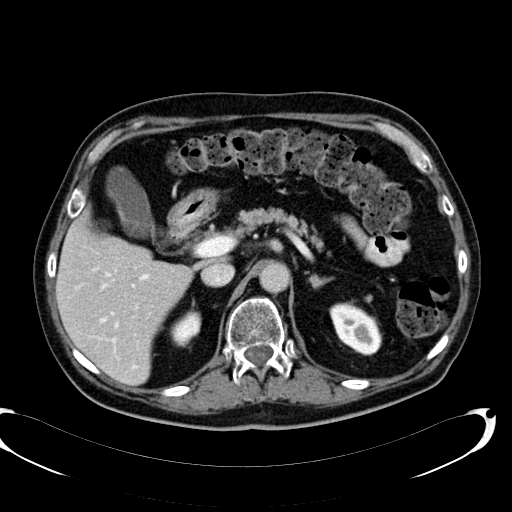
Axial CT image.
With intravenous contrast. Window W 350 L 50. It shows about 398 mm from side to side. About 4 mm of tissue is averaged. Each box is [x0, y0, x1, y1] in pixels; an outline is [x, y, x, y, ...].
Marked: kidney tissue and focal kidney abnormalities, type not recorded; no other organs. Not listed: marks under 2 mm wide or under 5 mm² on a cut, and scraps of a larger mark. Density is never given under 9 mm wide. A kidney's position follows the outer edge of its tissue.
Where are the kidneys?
Right kidney tissue: outline [192, 312, 198, 312, 200, 316, 199, 332, 197, 335, 189, 340, 187, 343, 178, 344, 173, 337, 174, 327, 184, 316]; the slice crosses its upper third. Left kidney tissue: outline [338, 304, 346, 304, 361, 309, 376, 320, 381, 336, 381, 344, 376, 353, 370, 355, 362, 355, 353, 350, 339, 339, 330, 316, 331, 308]; the slice crosses its upper third.
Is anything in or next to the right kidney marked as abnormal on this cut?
No. No focal abnormality is marked in the right kidney on this image.
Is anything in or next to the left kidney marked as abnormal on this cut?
No. No focal abnormality is marked in the left kidney on this image.